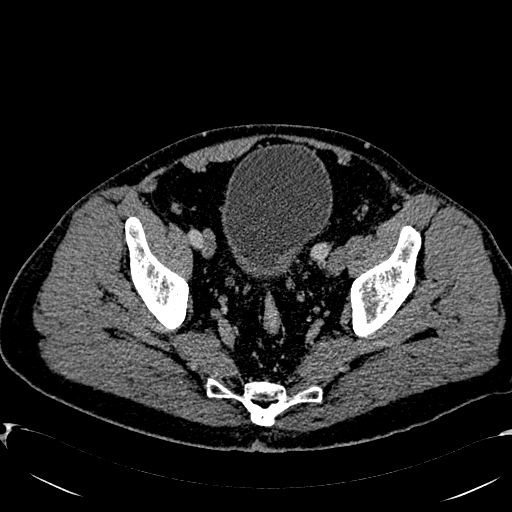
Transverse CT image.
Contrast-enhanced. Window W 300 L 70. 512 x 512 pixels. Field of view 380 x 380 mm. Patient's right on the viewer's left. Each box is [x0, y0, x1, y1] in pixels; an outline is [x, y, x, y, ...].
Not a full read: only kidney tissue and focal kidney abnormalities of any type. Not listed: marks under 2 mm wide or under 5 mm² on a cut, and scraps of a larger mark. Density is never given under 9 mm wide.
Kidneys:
This slice is about 14 cm below the level of the kidney and shows no kidney.